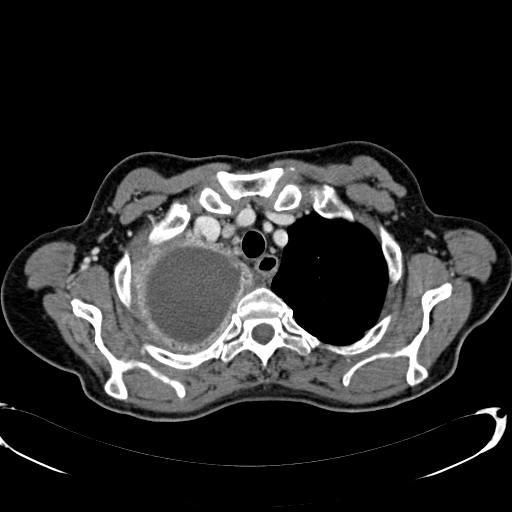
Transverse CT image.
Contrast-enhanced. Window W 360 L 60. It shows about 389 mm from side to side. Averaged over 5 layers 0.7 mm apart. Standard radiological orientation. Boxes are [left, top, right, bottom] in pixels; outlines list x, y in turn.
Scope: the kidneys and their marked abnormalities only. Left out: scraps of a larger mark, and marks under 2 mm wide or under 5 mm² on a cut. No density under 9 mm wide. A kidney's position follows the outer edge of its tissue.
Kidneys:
No kidney is on this slice, which lies about 24 cm above the level of the kidney.